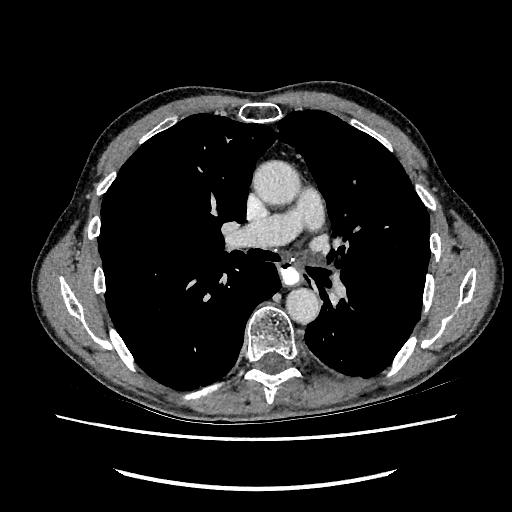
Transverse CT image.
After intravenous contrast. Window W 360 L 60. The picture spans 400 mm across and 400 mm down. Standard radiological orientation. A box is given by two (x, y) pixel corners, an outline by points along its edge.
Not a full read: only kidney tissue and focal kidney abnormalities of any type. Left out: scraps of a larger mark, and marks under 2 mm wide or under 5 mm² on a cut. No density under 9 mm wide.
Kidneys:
No kidney is on this slice, which lies about 15 cm above the level of the kidneys.